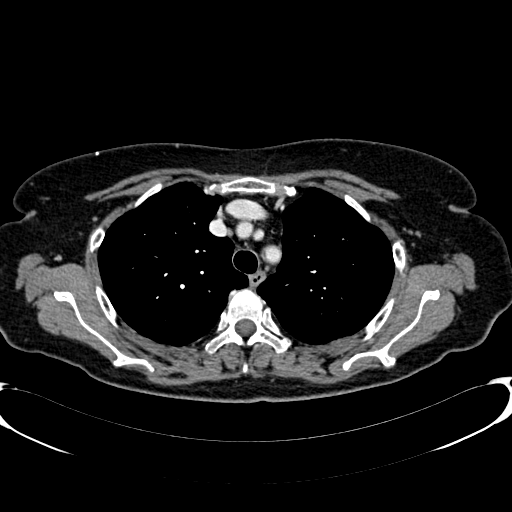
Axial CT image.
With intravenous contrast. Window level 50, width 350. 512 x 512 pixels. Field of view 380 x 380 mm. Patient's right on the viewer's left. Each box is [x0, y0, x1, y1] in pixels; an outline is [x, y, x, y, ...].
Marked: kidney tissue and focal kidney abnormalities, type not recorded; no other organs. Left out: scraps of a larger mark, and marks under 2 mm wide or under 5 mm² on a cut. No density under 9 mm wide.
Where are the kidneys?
This slice is roughly 21 cm above the level of the kidney and shows no kidney.
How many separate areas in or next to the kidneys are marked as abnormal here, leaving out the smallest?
None.